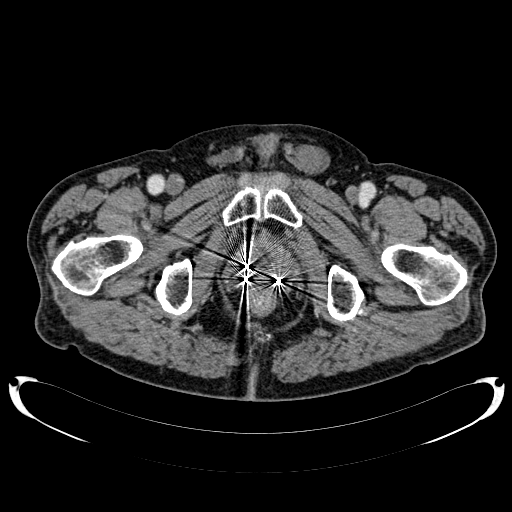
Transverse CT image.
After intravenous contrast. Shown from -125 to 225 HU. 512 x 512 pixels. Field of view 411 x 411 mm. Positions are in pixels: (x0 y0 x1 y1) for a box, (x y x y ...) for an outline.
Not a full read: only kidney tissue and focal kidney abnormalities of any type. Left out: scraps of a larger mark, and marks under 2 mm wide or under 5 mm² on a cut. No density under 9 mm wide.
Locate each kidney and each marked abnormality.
No kidney is on this slice, which lies roughly 18 cm below the level of the kidneys.